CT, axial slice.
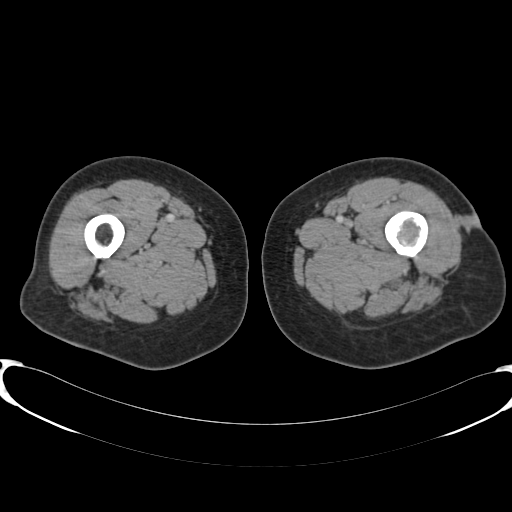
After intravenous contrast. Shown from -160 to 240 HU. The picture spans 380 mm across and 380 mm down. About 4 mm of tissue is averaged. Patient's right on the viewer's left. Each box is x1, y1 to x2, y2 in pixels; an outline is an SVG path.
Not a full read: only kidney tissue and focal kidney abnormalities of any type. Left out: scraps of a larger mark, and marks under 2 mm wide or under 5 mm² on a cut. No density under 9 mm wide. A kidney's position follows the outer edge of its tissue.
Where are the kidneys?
No kidney is on this slice, which lies about 28 cm below the level of the kidneys.
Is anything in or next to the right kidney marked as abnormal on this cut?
No.
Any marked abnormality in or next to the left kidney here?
No.